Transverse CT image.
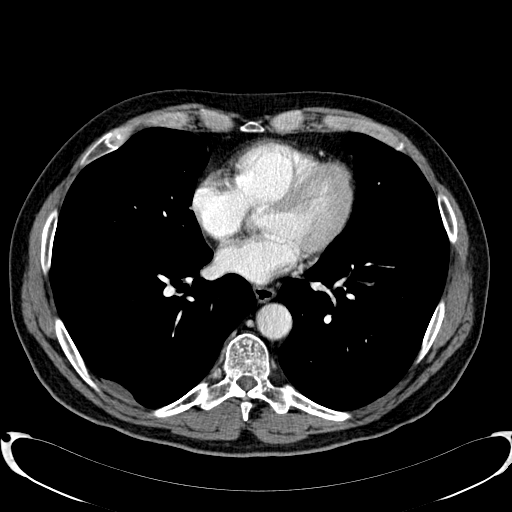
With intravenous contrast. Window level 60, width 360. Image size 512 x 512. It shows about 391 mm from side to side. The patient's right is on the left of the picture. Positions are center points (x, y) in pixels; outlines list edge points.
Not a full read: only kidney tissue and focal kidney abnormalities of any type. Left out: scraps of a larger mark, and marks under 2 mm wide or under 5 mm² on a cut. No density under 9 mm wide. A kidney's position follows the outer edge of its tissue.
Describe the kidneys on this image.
This slice is about 13 cm above the level of the kidney and shows no kidney.